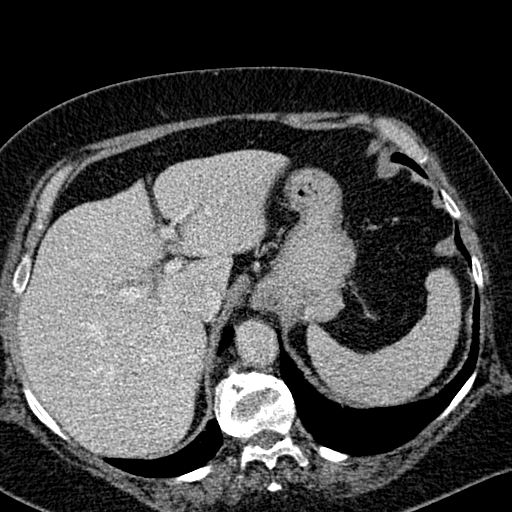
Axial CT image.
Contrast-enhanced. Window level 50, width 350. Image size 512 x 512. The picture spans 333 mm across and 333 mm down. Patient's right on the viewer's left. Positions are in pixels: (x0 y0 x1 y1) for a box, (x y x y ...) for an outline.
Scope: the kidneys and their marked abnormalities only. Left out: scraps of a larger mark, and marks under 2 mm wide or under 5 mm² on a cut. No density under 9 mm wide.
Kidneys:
No kidney is on this slice, which lies about 3 cm above the level of the kidneys.